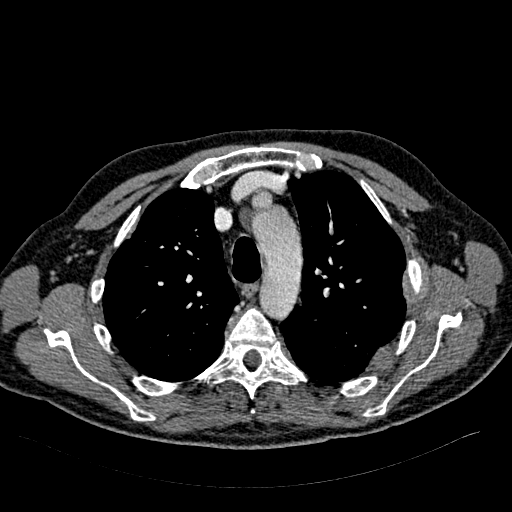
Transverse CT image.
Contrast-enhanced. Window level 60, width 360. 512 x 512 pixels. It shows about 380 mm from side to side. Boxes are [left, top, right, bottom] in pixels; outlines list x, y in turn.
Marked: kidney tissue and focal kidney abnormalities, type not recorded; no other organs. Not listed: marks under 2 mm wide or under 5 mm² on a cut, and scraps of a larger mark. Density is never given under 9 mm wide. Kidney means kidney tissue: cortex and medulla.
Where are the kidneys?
No kidney is on this slice, which lies roughly 20 cm above the level of the kidneys.
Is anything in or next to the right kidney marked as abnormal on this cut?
No.
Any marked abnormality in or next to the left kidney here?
No.